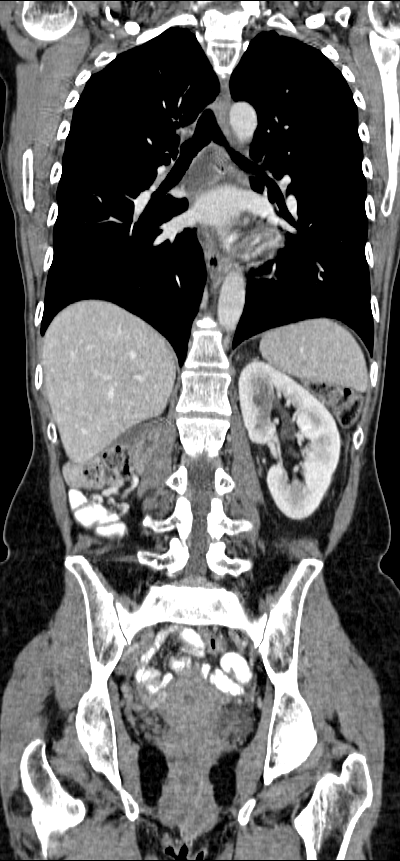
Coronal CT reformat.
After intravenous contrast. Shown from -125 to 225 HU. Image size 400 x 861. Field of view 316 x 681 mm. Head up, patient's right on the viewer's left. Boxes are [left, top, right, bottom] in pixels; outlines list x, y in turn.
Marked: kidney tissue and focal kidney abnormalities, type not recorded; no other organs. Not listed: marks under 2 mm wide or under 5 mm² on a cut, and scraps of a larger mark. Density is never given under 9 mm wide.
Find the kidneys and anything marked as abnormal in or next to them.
The right kidney is absent. Left kidney tissue: [237, 360, 343, 522].
The left kidney has a lesion of 12 by 8 mm, medial upper pole, at [251, 395, 268, 407].